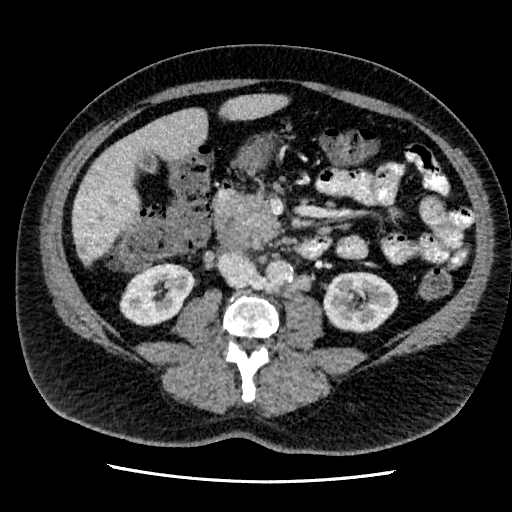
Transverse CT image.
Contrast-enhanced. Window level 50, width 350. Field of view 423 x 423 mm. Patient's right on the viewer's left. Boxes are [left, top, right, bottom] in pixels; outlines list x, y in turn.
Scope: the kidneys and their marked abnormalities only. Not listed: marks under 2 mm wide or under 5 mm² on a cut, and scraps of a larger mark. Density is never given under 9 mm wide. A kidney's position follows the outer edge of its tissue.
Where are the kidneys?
Right kidney tissue: outline [162, 264, 178, 265, 185, 268, 191, 273, 192, 277, 194, 278, 193, 287, 188, 297, 183, 302, 179, 311, 171, 318, 156, 324, 137, 323, 127, 317, 122, 309, 122, 299, 126, 292, 128, 284, 132, 278, 139, 273, 151, 267]. Left kidney tissue: outline [360, 272, 372, 274, 382, 278, 395, 289, 398, 295, 398, 306, 395, 312, 379, 328, 373, 330, 372, 332, 353, 332, 352, 330, 338, 328, 330, 321, 325, 311, 325, 294, 327, 294, 328, 288, 334, 280, 334, 278, 347, 273].
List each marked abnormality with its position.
No focal abnormality is marked in either kidney on this image.